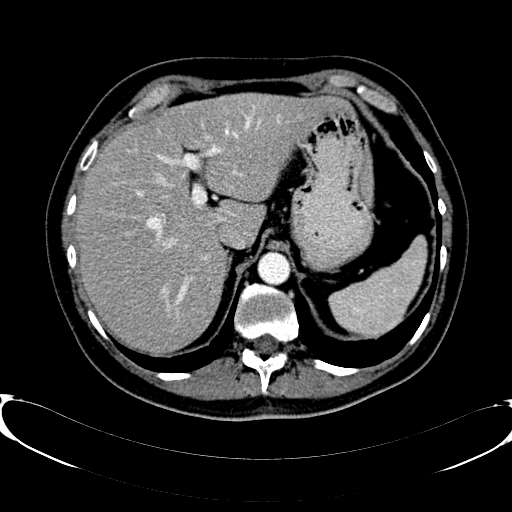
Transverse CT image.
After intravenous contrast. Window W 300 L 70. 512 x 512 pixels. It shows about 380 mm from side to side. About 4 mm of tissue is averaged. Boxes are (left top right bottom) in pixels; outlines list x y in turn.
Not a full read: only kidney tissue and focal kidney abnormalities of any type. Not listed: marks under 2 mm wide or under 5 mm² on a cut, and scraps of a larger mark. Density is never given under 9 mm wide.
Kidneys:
The slice lies above the level of the kidneys, by about 3 cm; no kidney tissue is cut.